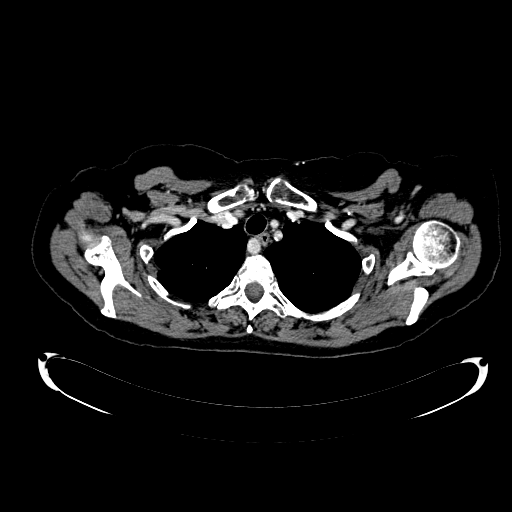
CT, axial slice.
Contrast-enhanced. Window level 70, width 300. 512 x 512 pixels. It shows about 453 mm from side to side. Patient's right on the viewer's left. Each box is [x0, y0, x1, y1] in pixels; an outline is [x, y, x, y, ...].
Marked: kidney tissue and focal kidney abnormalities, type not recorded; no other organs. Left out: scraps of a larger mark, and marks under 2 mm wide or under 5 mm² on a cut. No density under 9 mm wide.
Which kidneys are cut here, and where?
The slice lies above the level of the kidneys, by roughly 24 cm; no kidney tissue is cut.
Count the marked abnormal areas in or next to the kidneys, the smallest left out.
None.